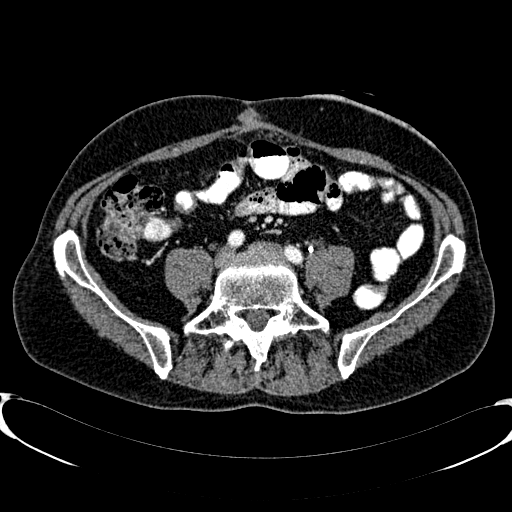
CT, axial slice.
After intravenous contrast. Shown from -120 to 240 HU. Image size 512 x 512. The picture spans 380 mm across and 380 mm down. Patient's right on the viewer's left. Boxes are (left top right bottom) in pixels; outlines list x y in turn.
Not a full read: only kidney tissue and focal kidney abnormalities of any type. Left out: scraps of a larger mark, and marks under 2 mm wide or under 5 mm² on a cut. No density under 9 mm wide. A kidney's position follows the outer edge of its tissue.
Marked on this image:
No kidney is on this slice, which lies roughly 6 cm below the level of the kidneys.